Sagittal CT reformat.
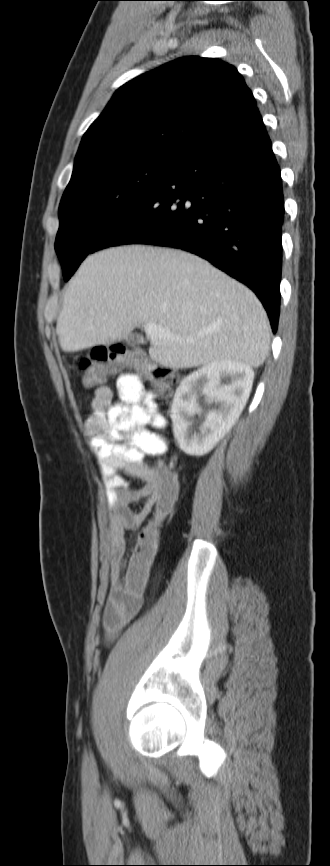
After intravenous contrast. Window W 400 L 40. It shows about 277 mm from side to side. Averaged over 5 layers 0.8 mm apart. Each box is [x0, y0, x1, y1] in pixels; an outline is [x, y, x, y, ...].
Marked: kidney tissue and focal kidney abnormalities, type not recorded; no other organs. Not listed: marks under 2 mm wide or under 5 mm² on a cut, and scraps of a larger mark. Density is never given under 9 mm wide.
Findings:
Right kidney tissue: outline [224, 360, 236, 361, 251, 368, 254, 372, 252, 391, 249, 400, 230, 432, 210, 452, 202, 457, 192, 457, 184, 453, 180, 449, 175, 440, 173, 421, 171, 417, 171, 407, 176, 392, 185, 377, 192, 372, 211, 363].
No focal abnormality is marked in the right kidney on this image.